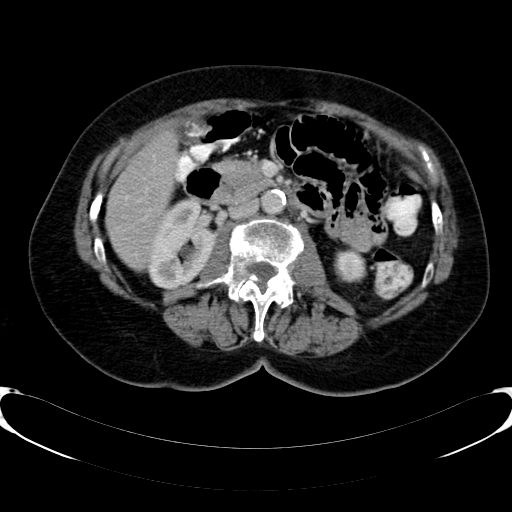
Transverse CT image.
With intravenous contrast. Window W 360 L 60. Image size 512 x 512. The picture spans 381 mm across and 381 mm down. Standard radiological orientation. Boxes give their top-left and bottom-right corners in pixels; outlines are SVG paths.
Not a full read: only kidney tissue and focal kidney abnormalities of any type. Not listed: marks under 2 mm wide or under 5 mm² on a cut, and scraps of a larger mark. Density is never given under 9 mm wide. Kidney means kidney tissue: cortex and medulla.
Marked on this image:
Right kidney tissue: outline M184 200H193L200 206L198 219L194 224L195 226L198 228L214 232L216 235L215 245L211 251V256L206 261L201 270L191 280L172 289L160 288L157 287L158 285L151 279L150 271L151 255L153 247L156 242V236L165 218L174 207Z. Left kidney tissue: outline M346 252H355L359 254L365 263L364 275L359 280H346L340 275L338 271L337 259L339 254Z, at the level of its lower third.
No focal lesion is recorded in either kidney on this cut.